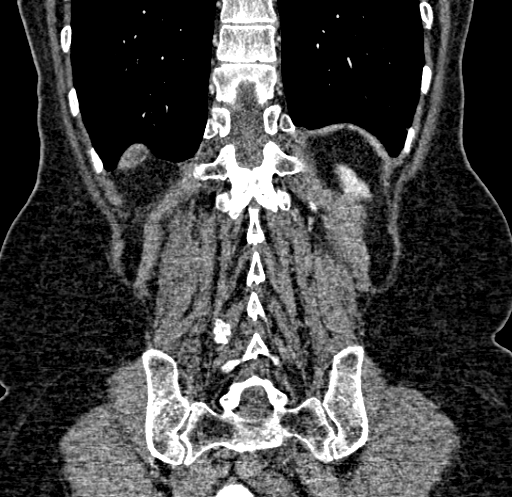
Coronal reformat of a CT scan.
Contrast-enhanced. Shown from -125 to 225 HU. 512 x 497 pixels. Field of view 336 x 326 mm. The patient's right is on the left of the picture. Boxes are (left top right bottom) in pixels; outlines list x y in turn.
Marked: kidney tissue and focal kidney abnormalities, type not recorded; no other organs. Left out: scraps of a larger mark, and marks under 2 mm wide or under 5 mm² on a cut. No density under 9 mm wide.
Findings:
No right kidney on this image. Left kidney tissue: (337 166 372 199).
No focal abnormality is recorded in the left kidney on this cut.